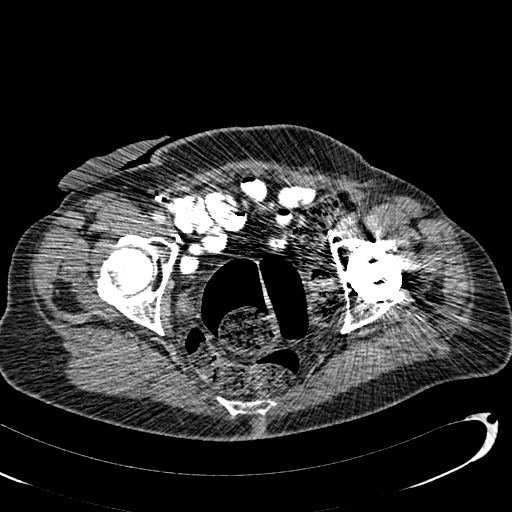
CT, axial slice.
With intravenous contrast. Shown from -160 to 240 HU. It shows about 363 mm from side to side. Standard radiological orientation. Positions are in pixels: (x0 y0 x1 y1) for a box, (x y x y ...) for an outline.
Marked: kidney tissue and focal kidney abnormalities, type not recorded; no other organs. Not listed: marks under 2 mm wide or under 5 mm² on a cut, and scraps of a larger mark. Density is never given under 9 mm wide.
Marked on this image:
This slice is roughly 12 cm below the level of the kidneys and shows no kidney.